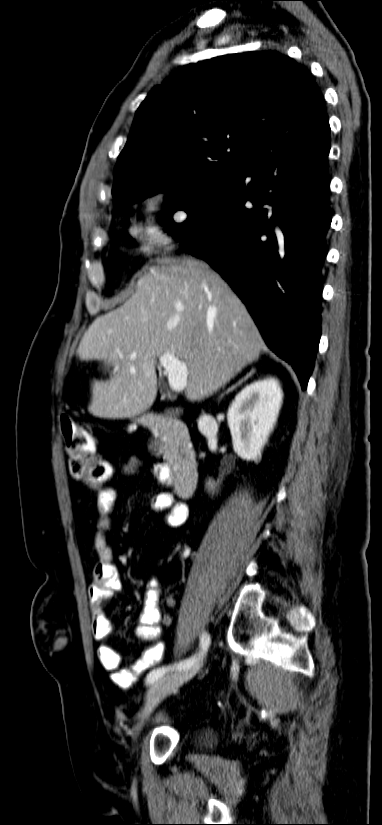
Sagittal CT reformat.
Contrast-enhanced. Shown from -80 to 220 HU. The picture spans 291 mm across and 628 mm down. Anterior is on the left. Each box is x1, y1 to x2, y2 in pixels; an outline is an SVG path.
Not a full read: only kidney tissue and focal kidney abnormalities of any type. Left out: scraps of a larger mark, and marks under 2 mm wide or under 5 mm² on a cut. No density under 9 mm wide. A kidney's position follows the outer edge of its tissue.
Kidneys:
Right kidney tissue: outline M266 378L275 379L280 384L282 392V403L280 412L277 416L276 423L269 434L258 459L255 461H244L237 455L234 450L233 439L228 423V412L231 404L244 388H246L250 384H253L259 380H263Z.